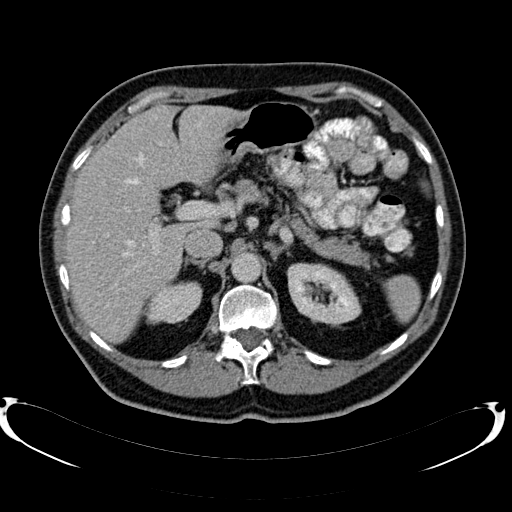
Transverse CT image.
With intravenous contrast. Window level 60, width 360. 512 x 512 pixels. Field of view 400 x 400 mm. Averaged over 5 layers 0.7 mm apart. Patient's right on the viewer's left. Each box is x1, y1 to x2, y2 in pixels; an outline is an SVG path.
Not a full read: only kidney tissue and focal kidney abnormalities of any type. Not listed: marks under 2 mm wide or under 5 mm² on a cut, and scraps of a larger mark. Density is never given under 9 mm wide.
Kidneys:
Right kidney x1=145 y1=281 x2=204 y2=325, at the level of its upper pole. Left kidney x1=286 y1=261 x2=361 y2=327, at the level of its upper pole.
No focal abnormality is marked in either kidney on this image.